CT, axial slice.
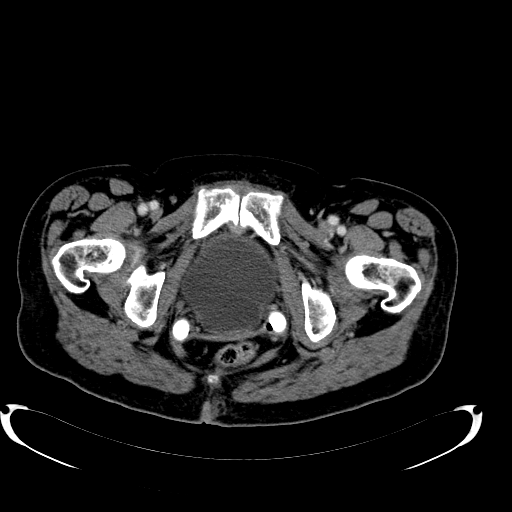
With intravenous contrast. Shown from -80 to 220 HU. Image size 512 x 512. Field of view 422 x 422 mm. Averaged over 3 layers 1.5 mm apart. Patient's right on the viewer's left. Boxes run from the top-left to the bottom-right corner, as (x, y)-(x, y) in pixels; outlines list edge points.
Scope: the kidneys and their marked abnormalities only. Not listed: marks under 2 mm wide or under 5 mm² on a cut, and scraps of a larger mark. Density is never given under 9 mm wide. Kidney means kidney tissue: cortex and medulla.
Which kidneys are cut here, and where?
The slice lies below the level of the kidneys, by roughly 20 cm; no kidney tissue is cut.
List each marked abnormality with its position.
None.